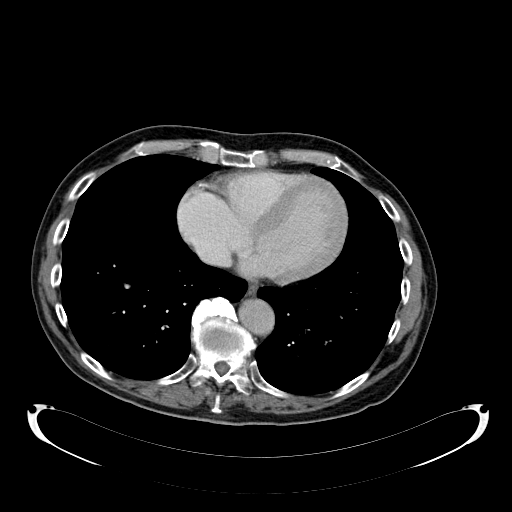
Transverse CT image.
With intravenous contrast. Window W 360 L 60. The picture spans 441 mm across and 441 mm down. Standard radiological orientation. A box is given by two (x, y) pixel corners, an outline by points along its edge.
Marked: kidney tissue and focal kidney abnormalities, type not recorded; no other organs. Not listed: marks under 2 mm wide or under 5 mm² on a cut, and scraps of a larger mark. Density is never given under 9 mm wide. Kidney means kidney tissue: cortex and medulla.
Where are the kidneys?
The slice lies above the level of the kidneys, by about 6 cm; no kidney tissue is cut.
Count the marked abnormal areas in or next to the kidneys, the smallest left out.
None.